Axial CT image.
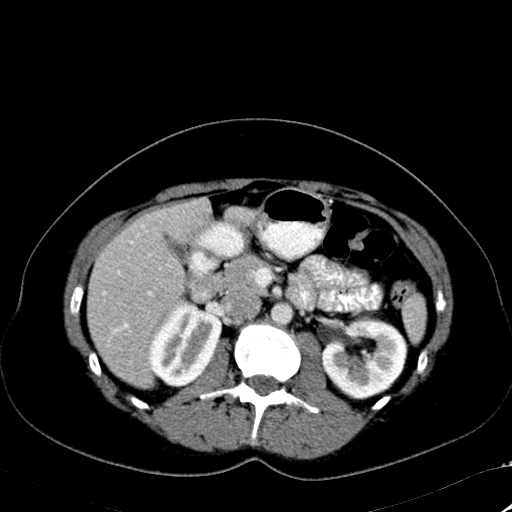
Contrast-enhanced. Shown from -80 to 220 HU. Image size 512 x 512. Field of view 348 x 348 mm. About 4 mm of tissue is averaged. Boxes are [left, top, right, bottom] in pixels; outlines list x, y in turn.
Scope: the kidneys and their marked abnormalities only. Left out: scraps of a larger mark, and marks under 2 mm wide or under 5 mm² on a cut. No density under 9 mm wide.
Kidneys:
Right kidney tissue: [147, 303, 224, 389], cut through its upper pole. Left kidney [321, 317, 409, 401], cut through its interpolar region.
No focal abnormality is marked in either kidney on this image.